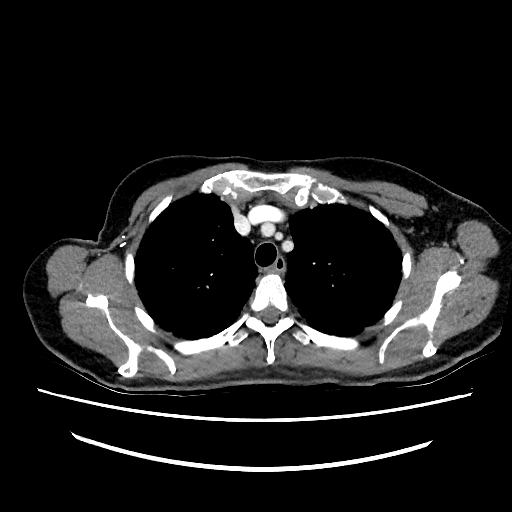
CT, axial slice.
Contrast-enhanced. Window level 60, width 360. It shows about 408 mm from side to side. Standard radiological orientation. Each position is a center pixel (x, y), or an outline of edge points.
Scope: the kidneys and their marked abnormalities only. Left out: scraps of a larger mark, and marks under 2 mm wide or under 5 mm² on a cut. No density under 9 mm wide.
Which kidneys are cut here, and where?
No kidney is on this slice, which lies about 21 cm above the level of the kidneys.
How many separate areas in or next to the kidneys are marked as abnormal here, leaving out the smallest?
None.